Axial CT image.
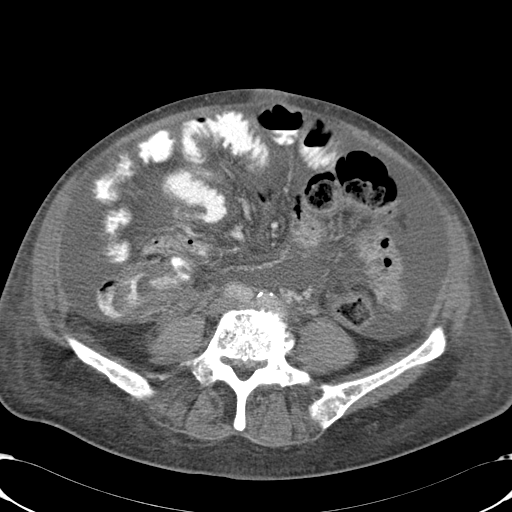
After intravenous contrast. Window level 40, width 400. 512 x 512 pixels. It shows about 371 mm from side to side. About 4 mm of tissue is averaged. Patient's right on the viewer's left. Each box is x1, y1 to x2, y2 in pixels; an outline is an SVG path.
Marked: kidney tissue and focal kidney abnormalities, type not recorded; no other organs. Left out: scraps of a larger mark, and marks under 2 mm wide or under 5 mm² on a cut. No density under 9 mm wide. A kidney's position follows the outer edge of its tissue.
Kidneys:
This slice is less than 3 cm below the level of the kidneys and shows no kidney.